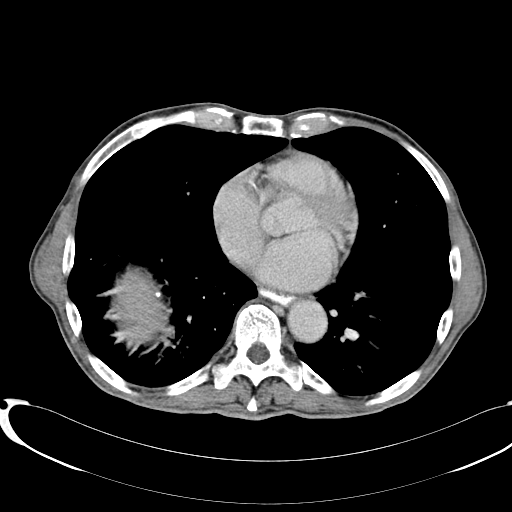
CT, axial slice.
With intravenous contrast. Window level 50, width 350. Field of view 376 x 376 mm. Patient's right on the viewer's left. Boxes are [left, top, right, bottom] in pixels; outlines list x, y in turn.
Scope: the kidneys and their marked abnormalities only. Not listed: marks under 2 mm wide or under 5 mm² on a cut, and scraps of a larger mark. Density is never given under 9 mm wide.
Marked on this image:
No kidney is on this slice, which lies roughly 8 cm above the level of the kidneys.